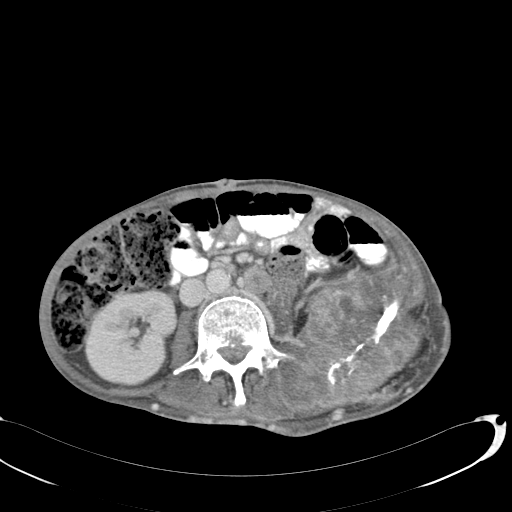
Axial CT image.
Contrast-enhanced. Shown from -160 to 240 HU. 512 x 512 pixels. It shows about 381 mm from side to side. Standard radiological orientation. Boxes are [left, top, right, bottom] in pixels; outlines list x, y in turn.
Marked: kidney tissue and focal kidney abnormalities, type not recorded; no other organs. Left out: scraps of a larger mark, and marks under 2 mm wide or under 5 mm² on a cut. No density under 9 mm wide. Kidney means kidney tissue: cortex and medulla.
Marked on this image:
Right kidney tissue: [84, 289, 178, 386]. The left kidney is absent.
The right kidney shows no marked abnormality here.